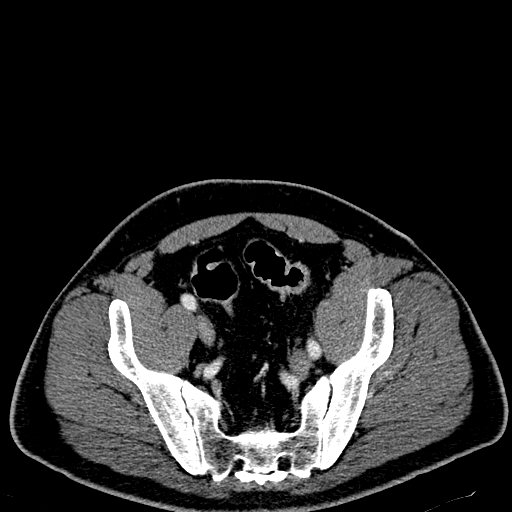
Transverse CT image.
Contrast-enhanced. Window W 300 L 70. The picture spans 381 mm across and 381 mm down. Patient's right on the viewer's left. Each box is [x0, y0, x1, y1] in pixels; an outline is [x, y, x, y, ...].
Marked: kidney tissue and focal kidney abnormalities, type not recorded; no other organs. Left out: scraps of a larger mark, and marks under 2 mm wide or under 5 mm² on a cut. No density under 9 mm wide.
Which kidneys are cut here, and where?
The slice lies below the level of the kidneys, by roughly 13 cm; no kidney tissue is cut.
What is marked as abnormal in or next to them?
None.